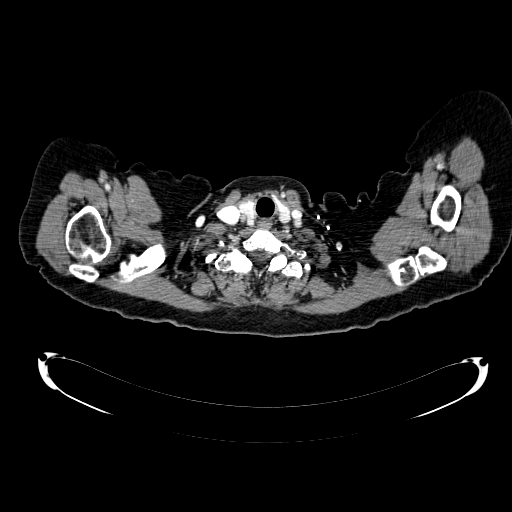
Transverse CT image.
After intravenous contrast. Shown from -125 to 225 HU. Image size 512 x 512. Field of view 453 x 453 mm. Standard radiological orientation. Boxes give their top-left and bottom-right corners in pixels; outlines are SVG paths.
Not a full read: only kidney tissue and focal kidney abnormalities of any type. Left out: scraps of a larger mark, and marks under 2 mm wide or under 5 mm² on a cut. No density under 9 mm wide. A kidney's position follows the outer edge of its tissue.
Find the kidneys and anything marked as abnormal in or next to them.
This slice is about 28 cm above the level of the kidneys and shows no kidney.